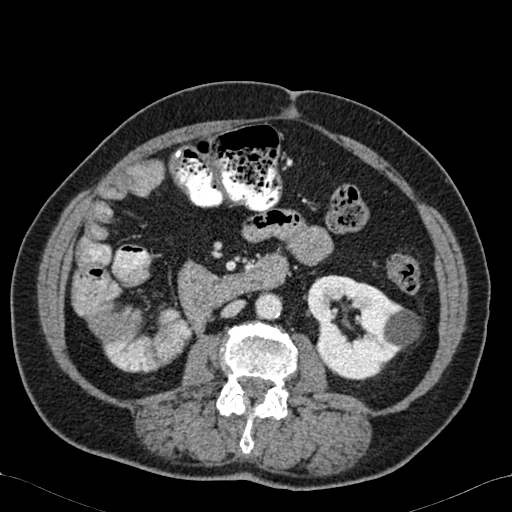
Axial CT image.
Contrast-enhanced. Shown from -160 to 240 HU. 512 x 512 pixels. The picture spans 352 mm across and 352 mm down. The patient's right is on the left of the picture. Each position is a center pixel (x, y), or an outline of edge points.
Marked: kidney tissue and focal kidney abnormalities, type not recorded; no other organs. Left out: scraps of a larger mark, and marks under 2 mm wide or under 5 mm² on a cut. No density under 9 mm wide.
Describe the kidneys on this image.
There is no right kidney. Left kidney tissue: outline (327, 276) (347, 276) (354, 281) (371, 285) (380, 290) (402, 309) (389, 317) (386, 322) (383, 333) (386, 341) (399, 347) (399, 350) (381, 370) (372, 377) (352, 379) (338, 375) (332, 371) (320, 357) (317, 349) (317, 341) (319, 340) (320, 333) (320, 326) (311, 308) (308, 305) (308, 294) (313, 285) (318, 280).
Lesion of the left kidney, lateral part, 28 x 24 mm, at center (401, 329); average density 5 HU, close to water in density.